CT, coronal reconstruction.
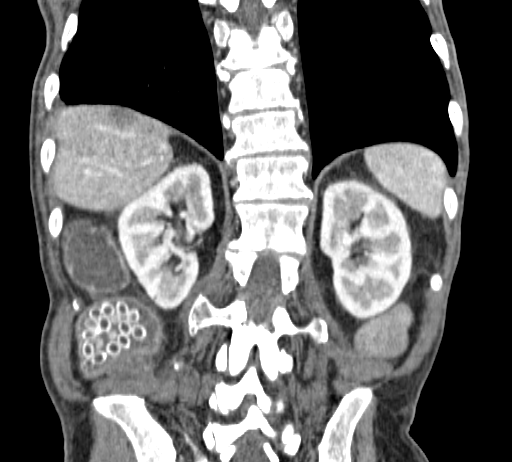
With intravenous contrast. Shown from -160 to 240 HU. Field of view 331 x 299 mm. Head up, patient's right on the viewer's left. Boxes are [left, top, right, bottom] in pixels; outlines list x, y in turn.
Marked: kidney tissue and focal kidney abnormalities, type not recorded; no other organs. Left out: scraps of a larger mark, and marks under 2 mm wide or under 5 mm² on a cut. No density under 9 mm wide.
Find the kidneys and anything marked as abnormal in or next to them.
Right kidney tissue: [117, 160, 216, 311]. Left kidney [319, 177, 414, 320].
No focal abnormality is recorded in either kidney on this cut.